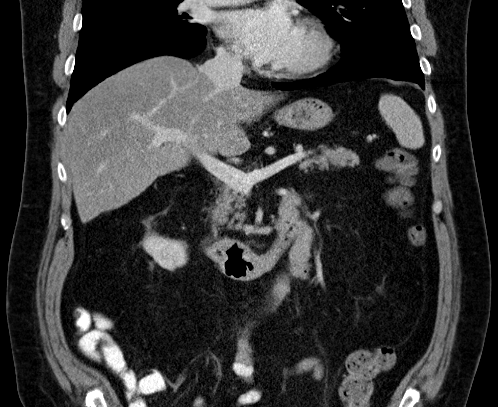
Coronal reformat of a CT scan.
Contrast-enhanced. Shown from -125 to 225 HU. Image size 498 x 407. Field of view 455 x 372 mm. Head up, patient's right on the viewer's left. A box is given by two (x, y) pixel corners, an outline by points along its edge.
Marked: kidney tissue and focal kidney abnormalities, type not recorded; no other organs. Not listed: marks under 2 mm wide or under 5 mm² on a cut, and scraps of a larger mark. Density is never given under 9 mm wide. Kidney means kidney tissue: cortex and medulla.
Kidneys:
Right kidney (141, 233)-(190, 273). No left kidney on this image.
No abnormality is recorded in the right kidney on this cut.